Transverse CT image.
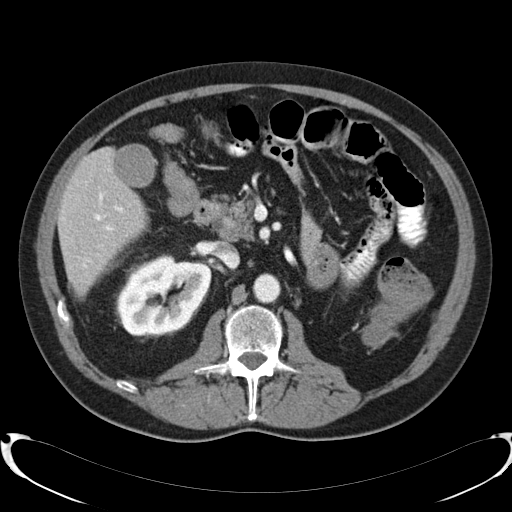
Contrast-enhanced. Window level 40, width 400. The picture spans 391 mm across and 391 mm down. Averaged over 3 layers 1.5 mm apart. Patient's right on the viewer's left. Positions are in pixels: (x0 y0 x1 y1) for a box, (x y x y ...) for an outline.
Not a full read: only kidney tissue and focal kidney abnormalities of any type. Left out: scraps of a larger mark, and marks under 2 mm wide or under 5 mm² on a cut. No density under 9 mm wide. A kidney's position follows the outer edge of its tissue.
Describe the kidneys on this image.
Right kidney tissue: outline (160 258 173 258 173 260 176 263 186 262 207 265 212 273 210 288 208 289 206 296 204 297 198 308 192 314 189 322 181 329 173 331 172 333 165 334 131 334 123 326 122 319 120 318 118 310 120 293 123 291 123 289 130 281 132 274 134 274 139 268 146 266 149 263 156 261). The left kidney is absent.